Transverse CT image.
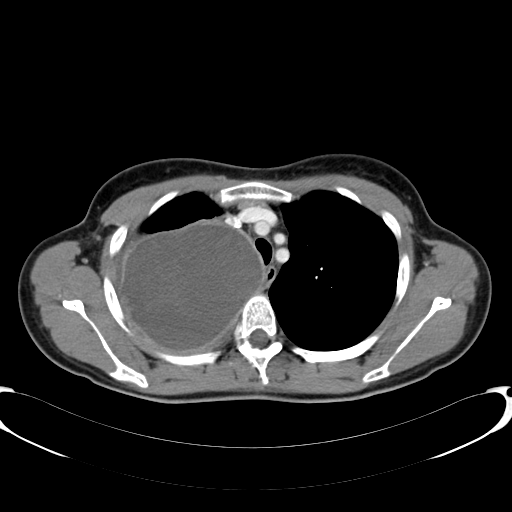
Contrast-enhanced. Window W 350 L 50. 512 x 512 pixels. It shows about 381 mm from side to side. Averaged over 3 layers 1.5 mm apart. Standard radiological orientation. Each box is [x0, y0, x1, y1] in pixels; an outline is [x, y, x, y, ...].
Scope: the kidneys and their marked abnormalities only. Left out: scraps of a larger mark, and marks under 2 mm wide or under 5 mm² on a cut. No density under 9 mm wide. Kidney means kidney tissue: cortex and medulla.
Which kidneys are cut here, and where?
This slice is about 19 cm above the level of the kidneys and shows no kidney.
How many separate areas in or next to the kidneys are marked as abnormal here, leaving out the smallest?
None.